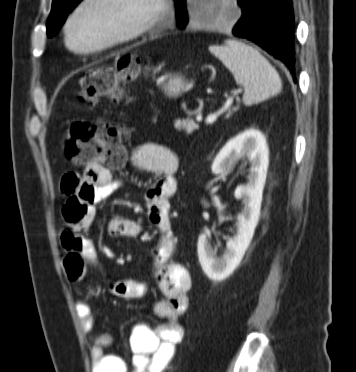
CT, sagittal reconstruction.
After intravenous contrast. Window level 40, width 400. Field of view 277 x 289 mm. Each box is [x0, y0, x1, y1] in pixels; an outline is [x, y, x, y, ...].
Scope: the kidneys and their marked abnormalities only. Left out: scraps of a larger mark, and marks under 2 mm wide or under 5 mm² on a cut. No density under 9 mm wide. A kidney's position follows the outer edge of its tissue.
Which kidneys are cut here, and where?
Left kidney [195, 127, 271, 284].
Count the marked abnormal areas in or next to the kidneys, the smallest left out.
None to list on this cut.